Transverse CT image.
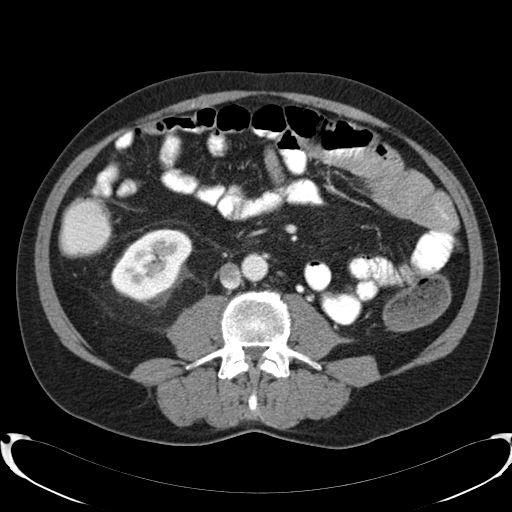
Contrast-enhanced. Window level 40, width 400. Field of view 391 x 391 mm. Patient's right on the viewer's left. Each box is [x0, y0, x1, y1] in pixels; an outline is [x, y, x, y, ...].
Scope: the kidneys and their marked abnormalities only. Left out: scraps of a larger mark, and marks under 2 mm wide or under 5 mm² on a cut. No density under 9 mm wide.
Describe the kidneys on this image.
Right kidney [111, 227, 194, 303], at the level of its lower third. The left kidney is not seen on this cut.